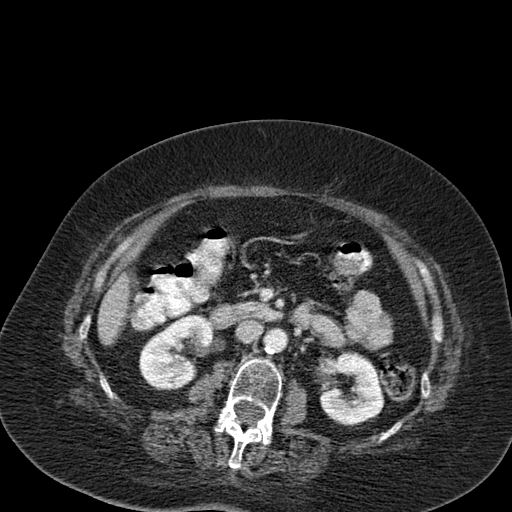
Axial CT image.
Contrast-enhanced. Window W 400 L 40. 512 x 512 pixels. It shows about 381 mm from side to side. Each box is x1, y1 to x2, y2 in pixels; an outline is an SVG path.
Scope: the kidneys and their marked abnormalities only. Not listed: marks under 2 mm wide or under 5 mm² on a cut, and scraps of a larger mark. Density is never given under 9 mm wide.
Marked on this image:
Right kidney tissue: outline M189 316L202 317L210 324L212 329L211 344L206 349L198 348V344L196 343L195 337L189 336L182 339L179 344L174 345L169 350V351L174 355L183 356L192 364V367L194 368V378L180 388H157L149 383L142 375L140 368L142 351L144 350L145 345L153 337L158 335L160 332L164 331L168 327H170L172 324L180 320L181 318Z; the slice crosses its mid portion. Left kidney tissue: outline M344 353H355L356 355L364 357L365 359L370 361L374 366L376 373L378 374L380 389L382 390V394L384 397V405L382 410L376 417L368 419L364 422L357 423L356 425H344L343 423L337 422L335 419L329 417L325 413L323 405L321 404V395L325 391L334 390L335 388L341 392V394L346 400L355 398L357 395L355 391L353 390L356 383V377L354 375L343 374L337 368V359Z, at the level of its mid portion.
No lesion is recorded in either kidney on this cut.